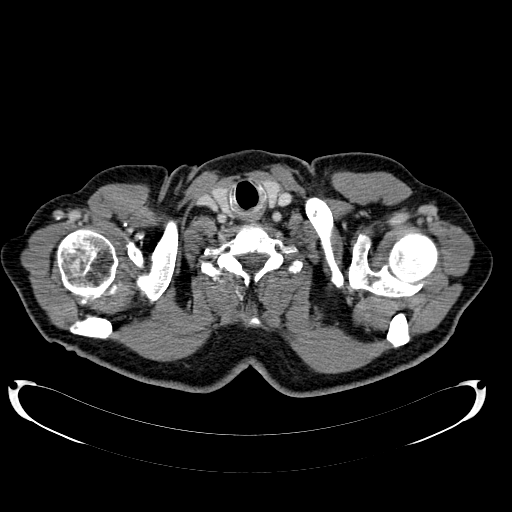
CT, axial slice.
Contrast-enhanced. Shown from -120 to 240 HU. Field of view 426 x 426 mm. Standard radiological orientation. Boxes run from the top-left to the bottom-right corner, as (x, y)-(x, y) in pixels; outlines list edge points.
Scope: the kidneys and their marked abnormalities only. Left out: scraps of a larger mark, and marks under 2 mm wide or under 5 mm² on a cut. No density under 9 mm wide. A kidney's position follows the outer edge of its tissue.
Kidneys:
No kidney is on this slice, which lies about 28 cm above the level of the kidneys.